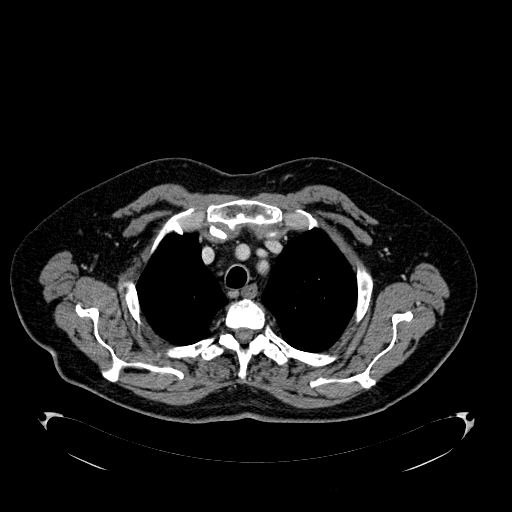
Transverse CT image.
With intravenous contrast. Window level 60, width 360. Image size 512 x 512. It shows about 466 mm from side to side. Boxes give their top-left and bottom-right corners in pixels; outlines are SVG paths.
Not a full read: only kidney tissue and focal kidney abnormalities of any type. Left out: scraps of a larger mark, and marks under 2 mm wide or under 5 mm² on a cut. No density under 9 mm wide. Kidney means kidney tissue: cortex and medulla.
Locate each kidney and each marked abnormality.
No kidney is on this slice, which lies about 27 cm above the level of the kidneys.